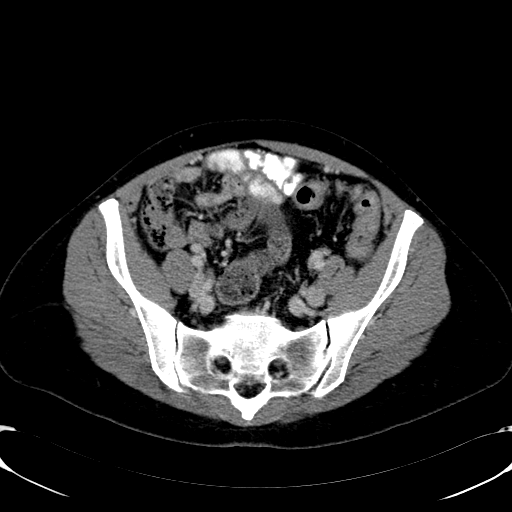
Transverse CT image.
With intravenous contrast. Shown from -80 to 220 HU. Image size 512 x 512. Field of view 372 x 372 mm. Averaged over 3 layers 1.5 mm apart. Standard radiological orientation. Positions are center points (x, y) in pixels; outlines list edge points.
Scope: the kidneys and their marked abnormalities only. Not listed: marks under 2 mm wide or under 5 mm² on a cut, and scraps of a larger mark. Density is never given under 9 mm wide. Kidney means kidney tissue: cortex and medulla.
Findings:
No kidney is on this slice, which lies about 7 cm below the level of the kidneys.